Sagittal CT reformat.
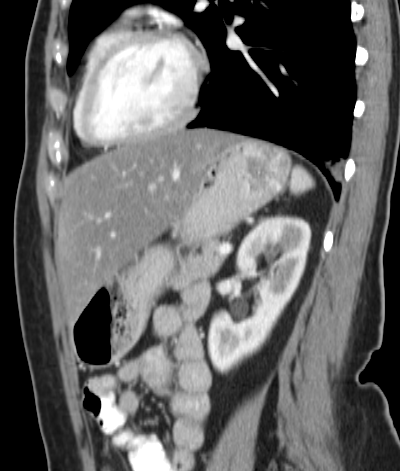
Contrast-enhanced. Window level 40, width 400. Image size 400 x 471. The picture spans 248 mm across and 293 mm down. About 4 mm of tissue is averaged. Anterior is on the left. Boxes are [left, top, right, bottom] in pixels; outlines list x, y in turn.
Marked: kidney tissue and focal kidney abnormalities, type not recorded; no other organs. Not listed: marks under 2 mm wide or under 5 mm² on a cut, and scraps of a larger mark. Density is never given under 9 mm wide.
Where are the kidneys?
Left kidney tissue: outline [276, 217, 297, 218, 307, 222, 310, 227, 311, 241, 306, 255, 302, 276, 289, 301, 276, 320, 276, 323, 261, 345, 254, 352, 242, 358, 233, 367, 228, 370, 219, 370, 212, 363, 208, 351, 209, 329, 212, 319, 215, 316, 222, 316, 236, 324, 242, 319, 251, 316, 258, 308, 261, 300, 260, 291, 267, 278, 276, 268, 279, 261, 280, 254, 269, 254, 266, 252, 262, 253, 255, 262, 255, 272, 252, 274, 239, 269, 237, 263, 237, 255, 238, 250, 241, 247, 244, 239, 252, 230, 262, 222].
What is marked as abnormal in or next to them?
No lesion is recorded in the left kidney on this cut.